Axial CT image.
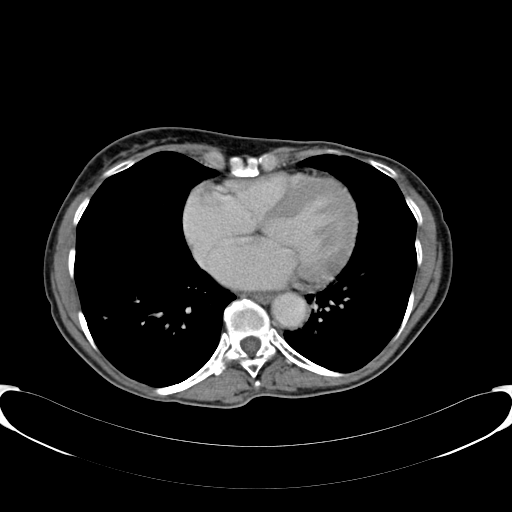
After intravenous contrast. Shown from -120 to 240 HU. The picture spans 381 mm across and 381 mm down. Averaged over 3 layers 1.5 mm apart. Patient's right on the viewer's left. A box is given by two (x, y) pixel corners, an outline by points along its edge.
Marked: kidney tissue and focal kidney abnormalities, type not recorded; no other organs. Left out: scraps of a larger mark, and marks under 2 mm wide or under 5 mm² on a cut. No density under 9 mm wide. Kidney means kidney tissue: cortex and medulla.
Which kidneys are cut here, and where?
The slice lies above the level of the kidneys, by roughly 7 cm; no kidney tissue is cut.
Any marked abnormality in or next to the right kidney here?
No.
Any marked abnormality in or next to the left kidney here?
No.